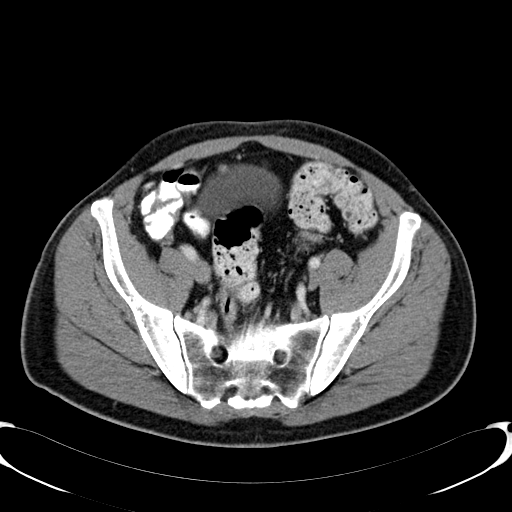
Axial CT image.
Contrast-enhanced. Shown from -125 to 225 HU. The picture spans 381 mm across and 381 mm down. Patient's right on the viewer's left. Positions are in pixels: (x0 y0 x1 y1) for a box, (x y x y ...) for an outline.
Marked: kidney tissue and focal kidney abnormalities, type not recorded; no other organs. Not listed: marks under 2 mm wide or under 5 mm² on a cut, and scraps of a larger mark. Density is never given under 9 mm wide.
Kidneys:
The slice lies below the level of the kidneys, by about 12 cm; no kidney tissue is cut.